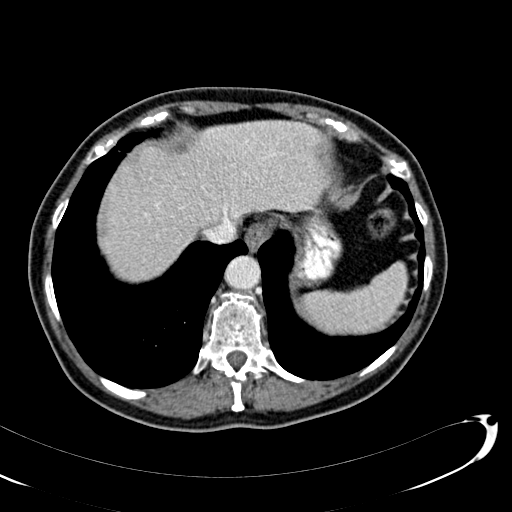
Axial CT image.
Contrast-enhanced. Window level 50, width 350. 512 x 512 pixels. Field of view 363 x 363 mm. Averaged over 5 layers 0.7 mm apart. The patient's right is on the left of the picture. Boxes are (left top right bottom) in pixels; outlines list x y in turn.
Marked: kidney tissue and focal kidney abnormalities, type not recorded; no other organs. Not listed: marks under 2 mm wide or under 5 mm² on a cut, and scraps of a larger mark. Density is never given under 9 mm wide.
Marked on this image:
No kidney is on this slice, which lies roughly 4 cm above the level of the kidneys.